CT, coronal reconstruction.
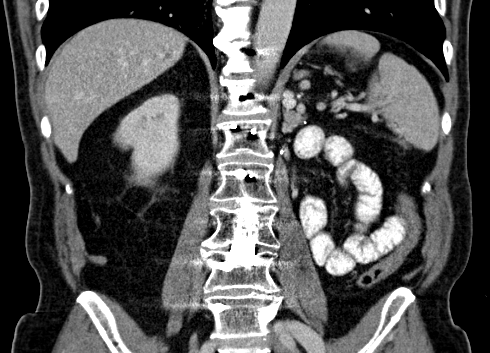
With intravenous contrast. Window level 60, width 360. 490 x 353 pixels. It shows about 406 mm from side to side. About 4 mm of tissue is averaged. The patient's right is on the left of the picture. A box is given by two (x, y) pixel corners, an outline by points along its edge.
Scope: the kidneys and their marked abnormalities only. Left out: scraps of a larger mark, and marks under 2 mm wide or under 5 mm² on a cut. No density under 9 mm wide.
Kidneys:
The right renal parenchyma is at (115, 93)-(182, 177). No left kidney on this image.
The right kidney shows no marked focal lesion here.